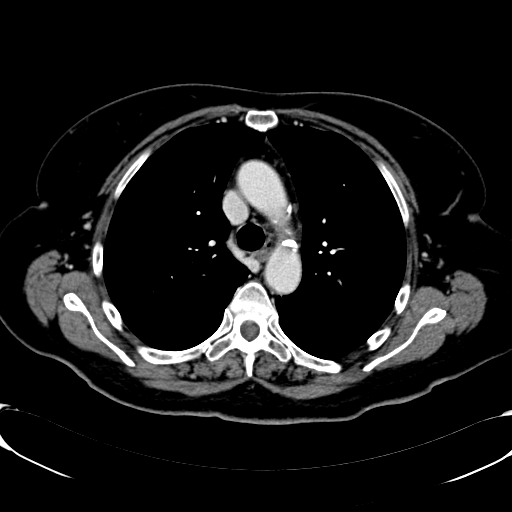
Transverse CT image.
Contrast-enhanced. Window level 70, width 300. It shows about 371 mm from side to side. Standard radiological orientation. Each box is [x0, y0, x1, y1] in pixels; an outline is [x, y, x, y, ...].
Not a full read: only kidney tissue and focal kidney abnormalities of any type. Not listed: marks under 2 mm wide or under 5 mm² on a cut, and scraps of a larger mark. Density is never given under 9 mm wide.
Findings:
The slice lies above the level of the kidneys, by about 15 cm; no kidney tissue is cut.